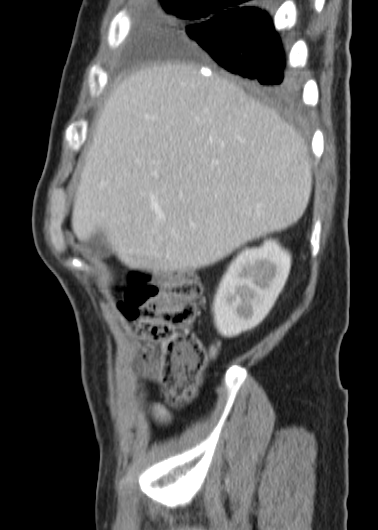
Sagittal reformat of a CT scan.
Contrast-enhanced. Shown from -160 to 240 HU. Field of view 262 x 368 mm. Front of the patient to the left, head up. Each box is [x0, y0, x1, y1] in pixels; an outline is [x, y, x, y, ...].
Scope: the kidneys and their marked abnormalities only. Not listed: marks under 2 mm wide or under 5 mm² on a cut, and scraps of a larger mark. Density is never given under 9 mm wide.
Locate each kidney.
Right kidney tissue: outline [264, 244, 274, 244, 285, 251, 289, 261, 289, 268, 286, 279, 275, 302, 263, 320, 261, 320, 239, 334, 225, 335, 218, 329, 216, 325, 212, 301, 216, 297, 218, 290, 230, 266, 236, 258, 248, 249, 256, 246, 261, 246].
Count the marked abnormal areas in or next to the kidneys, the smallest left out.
None.
No focal lesion is recorded in the right kidney on this cut.